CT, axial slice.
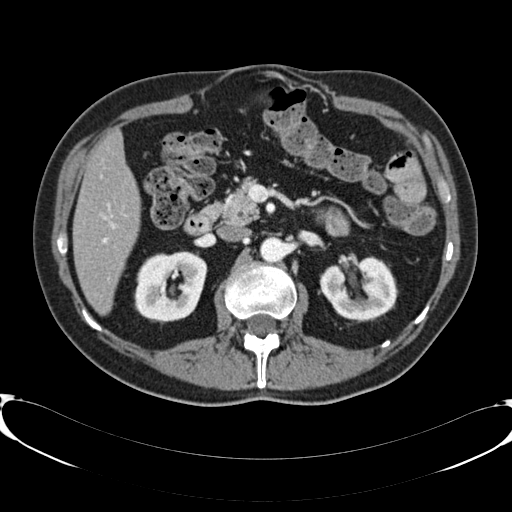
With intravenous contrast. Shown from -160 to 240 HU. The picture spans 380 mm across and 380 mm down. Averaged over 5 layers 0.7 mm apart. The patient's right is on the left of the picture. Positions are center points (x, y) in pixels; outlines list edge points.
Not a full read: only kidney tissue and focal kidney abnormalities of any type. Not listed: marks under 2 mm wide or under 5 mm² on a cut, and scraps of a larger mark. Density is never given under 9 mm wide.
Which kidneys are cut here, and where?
Right kidney tissue: outline (181, 252) (191, 253) (192, 255) (195, 255) (205, 261) (206, 264) (206, 279) (205, 283) (203, 284) (201, 296) (199, 297) (197, 306) (186, 317) (172, 319) (171, 321) (160, 321) (159, 319) (148, 319) (144, 317) (136, 309) (135, 295) (137, 287) (137, 276) (139, 275) (140, 268) (148, 259) (156, 255) (174, 255) (175, 253). Left kidney tissue: outline (366, 257) (375, 257) (376, 259) (383, 261) (391, 271) (393, 278) (395, 279) (397, 291) (395, 305) (387, 313) (375, 319) (366, 319) (365, 321) (357, 321) (356, 319) (342, 317) (334, 310) (330, 301) (322, 292) (322, 275) (329, 267) (340, 268) (342, 274) (344, 275) (344, 283) (342, 284) (344, 284) (345, 289) (350, 297) (354, 300) (365, 299) (366, 295) (364, 289) (362, 288) (362, 283) (364, 282) (364, 277) (362, 276) (360, 263).
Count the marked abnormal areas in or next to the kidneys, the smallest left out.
None.
No focal abnormality is marked in either kidney on this image.